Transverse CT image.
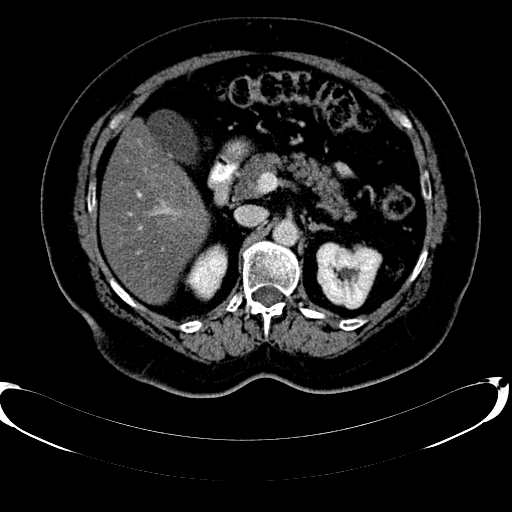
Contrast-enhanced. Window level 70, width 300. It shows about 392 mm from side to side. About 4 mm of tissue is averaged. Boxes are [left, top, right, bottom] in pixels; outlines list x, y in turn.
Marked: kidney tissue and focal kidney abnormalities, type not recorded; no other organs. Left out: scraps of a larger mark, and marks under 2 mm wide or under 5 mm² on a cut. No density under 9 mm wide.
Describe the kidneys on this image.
Right kidney [187, 244, 230, 301], cut through its upper pole. The left renal parenchyma is at [315, 241, 384, 311].
No focal abnormality is marked in either kidney on this image.